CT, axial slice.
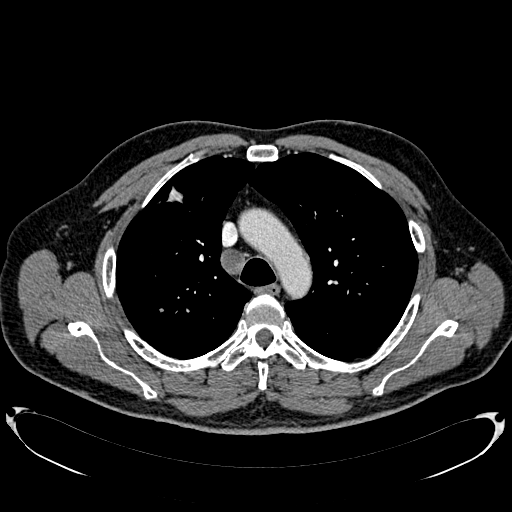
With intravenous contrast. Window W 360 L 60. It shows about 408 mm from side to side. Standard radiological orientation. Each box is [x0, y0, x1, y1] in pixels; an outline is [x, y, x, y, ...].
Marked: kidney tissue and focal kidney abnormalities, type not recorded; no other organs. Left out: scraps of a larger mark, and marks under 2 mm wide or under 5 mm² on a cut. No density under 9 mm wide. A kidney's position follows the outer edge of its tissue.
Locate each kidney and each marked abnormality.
No kidney is on this slice, which lies about 23 cm above the level of the kidneys.